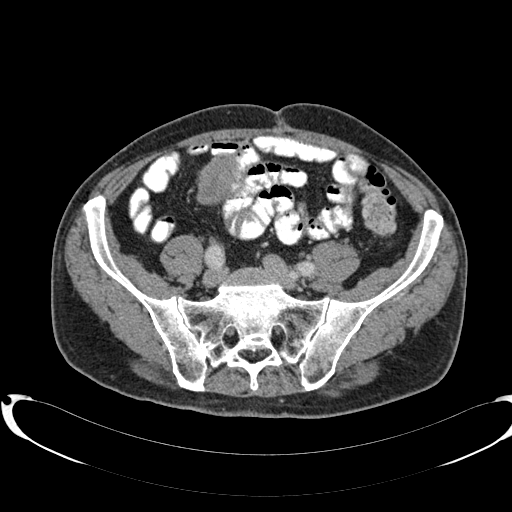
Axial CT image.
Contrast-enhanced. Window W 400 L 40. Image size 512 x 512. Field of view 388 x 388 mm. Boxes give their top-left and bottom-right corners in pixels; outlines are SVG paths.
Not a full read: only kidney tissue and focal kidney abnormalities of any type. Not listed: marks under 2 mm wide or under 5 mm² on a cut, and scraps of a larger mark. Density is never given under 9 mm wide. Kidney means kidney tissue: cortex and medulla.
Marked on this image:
The slice lies below the level of the kidneys, by about 6 cm; no kidney tissue is cut.